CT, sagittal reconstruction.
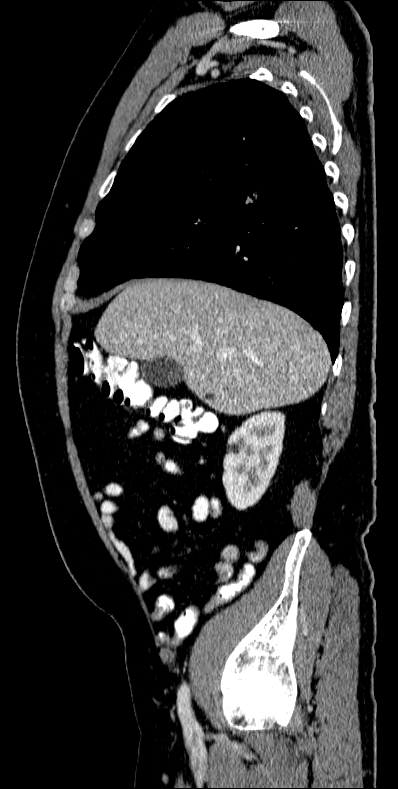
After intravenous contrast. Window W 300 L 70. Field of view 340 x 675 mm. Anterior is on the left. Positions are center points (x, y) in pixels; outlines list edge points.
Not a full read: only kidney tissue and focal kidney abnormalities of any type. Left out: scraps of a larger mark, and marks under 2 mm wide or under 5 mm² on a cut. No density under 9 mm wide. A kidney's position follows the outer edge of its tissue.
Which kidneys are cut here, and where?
Right kidney tissue: outline (261, 412) (279, 412) (281, 414) (284, 414) (283, 445) (279, 458) (277, 460) (274, 475) (269, 481) (265, 491) (253, 505) (251, 505) (245, 510) (239, 510) (235, 507) (226, 494) (225, 483) (223, 480) (225, 463) (224, 460) (227, 457) (228, 453) (238, 454) (241, 450) (242, 447) (239, 444) (235, 444) (233, 442) (230, 444) (229, 443) (230, 437) (237, 428) (239, 428) (247, 419).
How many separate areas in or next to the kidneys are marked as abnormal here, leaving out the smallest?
One.
The right kidney has a focal abnormality of 14 x 11 mm, anterior mid portion, at center (234, 448); mean about 10 HU, hypodense to the adjacent parenchyma (140 HU).